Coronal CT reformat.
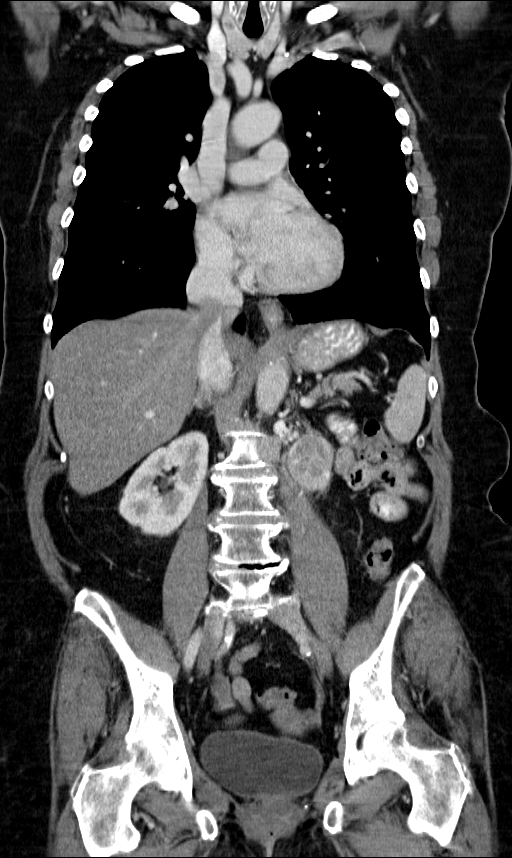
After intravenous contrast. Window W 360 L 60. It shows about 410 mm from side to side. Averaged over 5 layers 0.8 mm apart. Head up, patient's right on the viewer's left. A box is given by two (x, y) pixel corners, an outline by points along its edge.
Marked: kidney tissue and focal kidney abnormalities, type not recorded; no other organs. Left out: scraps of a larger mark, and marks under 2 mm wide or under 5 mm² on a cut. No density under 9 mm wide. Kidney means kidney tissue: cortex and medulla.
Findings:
The right renal parenchyma is at (119, 430)-(210, 536). The left renal fossa holds no kidney.
No focal abnormality is recorded in the right kidney on this cut.